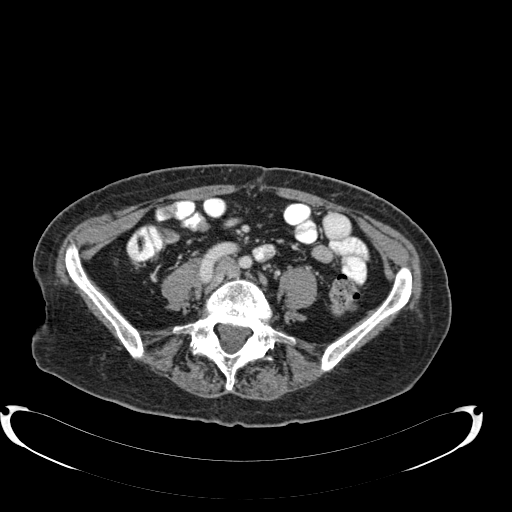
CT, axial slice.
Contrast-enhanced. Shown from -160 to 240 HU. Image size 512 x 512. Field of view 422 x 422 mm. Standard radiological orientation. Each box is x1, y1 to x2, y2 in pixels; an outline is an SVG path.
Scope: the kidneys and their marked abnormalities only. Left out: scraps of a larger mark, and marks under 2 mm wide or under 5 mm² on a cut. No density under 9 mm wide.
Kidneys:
The slice lies below the level of the kidneys, by roughly 5 cm; no kidney tissue is cut.